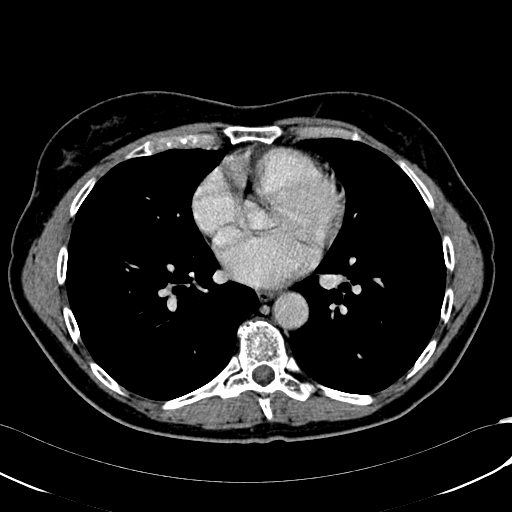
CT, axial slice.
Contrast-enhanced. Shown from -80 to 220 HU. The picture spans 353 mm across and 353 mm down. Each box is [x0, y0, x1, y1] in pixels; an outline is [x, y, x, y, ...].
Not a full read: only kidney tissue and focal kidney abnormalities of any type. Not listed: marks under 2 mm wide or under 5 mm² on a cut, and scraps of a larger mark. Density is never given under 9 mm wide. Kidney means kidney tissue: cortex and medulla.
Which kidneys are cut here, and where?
No kidney is on this slice, which lies about 10 cm above the level of the kidneys.
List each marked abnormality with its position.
None.